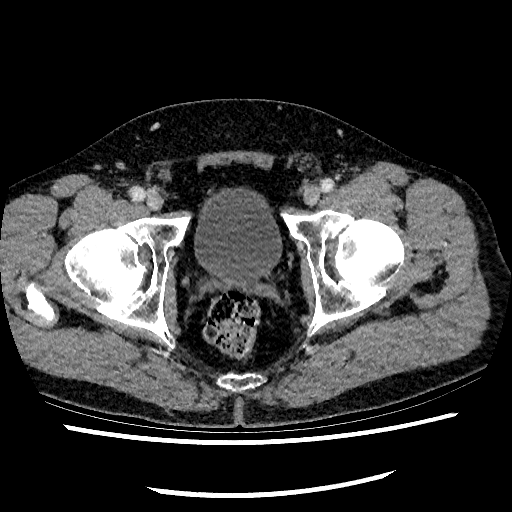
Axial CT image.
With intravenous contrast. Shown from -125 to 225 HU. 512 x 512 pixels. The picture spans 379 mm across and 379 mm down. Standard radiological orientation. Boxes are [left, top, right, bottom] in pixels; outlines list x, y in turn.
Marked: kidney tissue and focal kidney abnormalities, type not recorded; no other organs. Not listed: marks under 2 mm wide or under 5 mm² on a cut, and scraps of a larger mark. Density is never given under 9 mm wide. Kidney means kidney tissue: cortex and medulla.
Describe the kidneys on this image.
The slice lies below the level of the kidneys, by about 18 cm; no kidney tissue is cut.